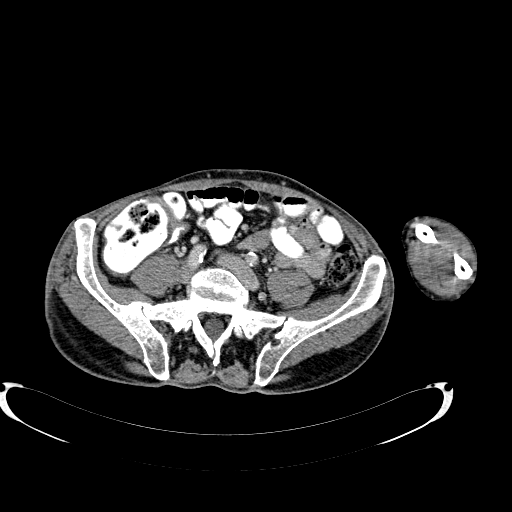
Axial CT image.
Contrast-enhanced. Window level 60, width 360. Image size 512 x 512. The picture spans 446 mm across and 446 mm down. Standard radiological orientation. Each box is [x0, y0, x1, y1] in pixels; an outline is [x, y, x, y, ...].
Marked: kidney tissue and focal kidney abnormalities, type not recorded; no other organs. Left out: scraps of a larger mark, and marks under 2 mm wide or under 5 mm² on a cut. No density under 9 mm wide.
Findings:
No kidney is on this slice, which lies about 5 cm below the level of the kidneys.